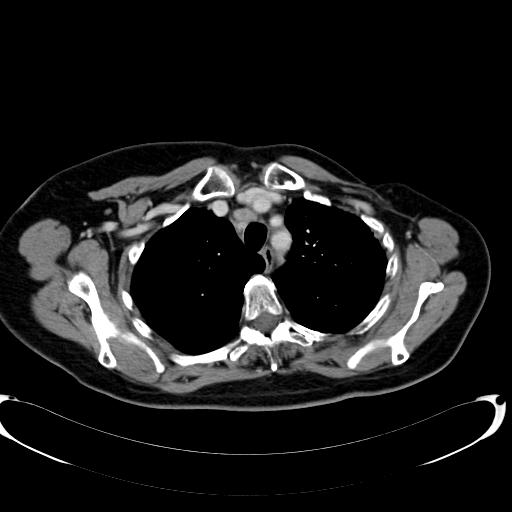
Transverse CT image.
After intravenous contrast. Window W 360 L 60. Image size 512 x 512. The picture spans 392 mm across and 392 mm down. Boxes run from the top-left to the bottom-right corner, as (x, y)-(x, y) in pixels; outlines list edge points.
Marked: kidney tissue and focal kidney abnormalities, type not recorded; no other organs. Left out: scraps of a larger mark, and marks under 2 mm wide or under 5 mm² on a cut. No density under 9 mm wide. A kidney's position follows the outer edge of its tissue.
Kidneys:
This slice is roughly 21 cm above the level of the kidneys and shows no kidney.